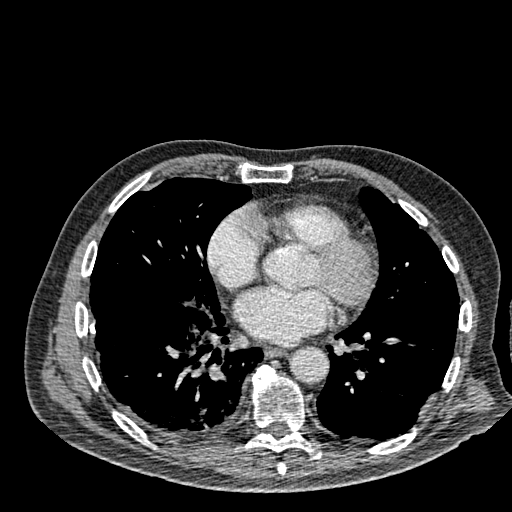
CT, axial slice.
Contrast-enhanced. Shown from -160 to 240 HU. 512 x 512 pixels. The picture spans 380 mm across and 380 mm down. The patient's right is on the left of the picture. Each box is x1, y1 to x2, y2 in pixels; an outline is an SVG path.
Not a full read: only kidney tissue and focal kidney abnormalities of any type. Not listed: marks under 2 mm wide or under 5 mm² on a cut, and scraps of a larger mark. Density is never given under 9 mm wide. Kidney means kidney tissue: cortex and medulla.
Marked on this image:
The slice lies above the level of the kidney, by about 11 cm; no kidney tissue is cut.